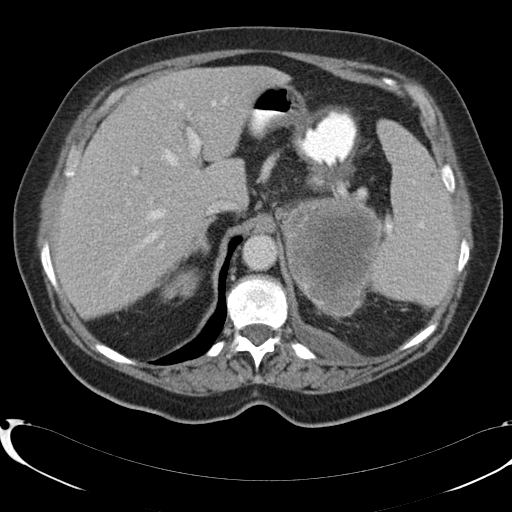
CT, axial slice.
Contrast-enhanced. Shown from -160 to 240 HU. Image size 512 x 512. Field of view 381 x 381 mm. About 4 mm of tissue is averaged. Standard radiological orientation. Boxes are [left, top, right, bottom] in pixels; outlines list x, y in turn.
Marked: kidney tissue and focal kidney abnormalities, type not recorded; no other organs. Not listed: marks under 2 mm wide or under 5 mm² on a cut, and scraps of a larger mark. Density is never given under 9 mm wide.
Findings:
The right renal parenchyma is at [159, 268, 202, 300], cut through its upper pole. No left kidney tissue is outlined on this cut, only the mass.
90 mm mass next to the left kidney, outline [329, 197, 348, 199, 369, 207, 376, 213, 380, 223, 380, 236, 377, 243, 377, 247, 370, 262, 363, 288, 362, 299, 357, 307, 344, 316, 329, 314, 317, 307, 297, 283, 295, 276, 288, 264, 287, 243, 285, 239, 285, 224, 288, 211, 292, 207, 298, 205, 303, 201, 315, 198]; more likely adrenal than renal; mean about 35 HU.